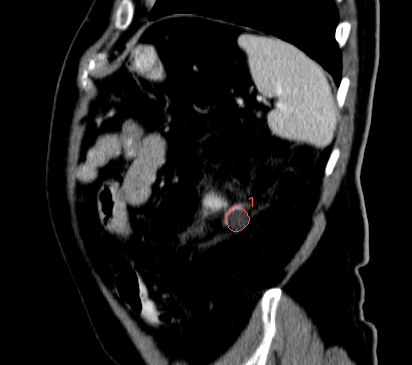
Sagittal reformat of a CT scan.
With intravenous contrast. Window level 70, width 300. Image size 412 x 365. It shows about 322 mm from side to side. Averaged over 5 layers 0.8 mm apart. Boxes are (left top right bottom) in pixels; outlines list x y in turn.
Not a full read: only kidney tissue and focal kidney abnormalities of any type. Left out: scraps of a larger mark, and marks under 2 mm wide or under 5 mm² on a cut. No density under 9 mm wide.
Left kidney (202 194 227 213).
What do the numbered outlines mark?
1. Focal lesion of the left kidney, 18 mm, about 0 HU inside, close to water in density, lower than the kidney tissue beside it (about 70 HU).